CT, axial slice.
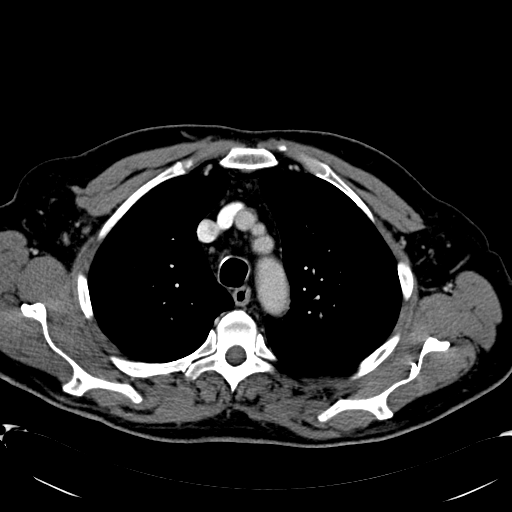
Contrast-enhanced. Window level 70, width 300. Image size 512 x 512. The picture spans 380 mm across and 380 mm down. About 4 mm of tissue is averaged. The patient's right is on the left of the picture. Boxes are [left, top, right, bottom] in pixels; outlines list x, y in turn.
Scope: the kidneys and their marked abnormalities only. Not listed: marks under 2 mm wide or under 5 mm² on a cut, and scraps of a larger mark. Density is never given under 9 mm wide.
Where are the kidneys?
The slice lies above the level of the kidney, by roughly 23 cm; no kidney tissue is cut.
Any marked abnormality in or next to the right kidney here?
No.
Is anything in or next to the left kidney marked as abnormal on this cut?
No.